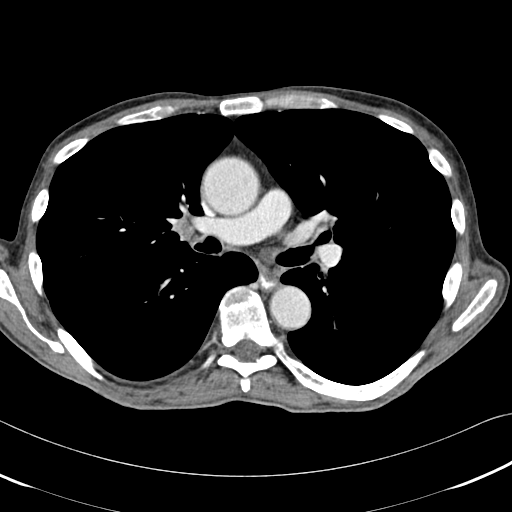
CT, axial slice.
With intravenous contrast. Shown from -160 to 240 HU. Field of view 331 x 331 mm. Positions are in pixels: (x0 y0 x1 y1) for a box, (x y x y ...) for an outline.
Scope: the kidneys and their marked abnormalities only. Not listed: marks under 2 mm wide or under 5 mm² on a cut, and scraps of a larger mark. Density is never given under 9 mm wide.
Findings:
The slice lies above the level of the kidneys, by about 12 cm; no kidney tissue is cut.